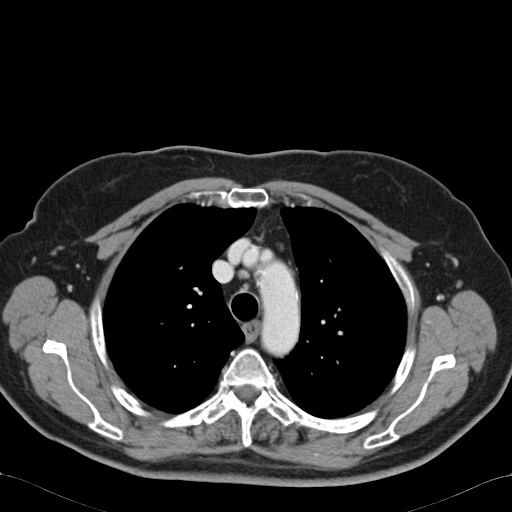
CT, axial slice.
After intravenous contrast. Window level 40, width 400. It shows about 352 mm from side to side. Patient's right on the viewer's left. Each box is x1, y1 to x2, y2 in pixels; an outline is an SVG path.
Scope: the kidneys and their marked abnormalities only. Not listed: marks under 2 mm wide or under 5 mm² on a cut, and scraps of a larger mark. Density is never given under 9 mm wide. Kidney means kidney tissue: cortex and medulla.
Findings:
No kidney is on this slice, which lies roughly 20 cm above the level of the kidney.